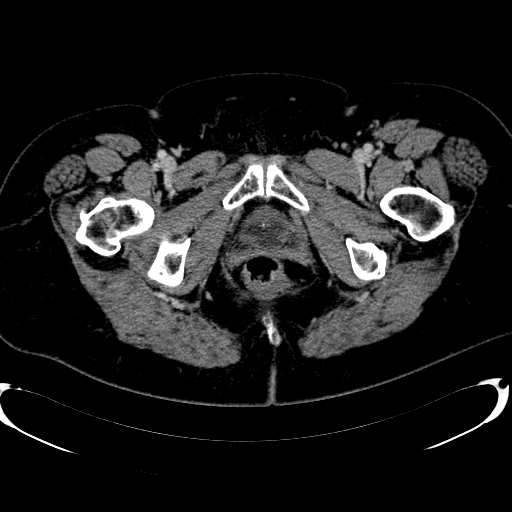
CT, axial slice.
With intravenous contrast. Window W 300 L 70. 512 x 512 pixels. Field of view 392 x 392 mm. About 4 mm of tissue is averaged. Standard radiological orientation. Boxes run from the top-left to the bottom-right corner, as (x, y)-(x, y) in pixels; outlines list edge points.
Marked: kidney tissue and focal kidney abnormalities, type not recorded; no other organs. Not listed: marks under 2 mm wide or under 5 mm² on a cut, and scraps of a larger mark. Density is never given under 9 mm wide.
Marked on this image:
No kidney is on this slice, which lies about 18 cm below the level of the kidneys.